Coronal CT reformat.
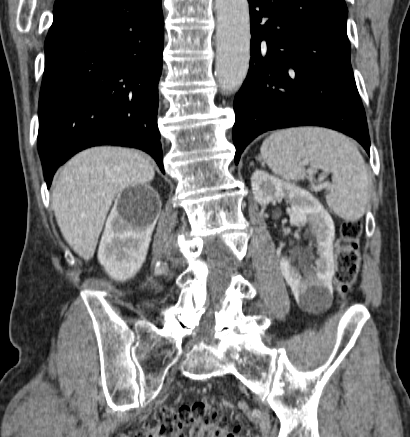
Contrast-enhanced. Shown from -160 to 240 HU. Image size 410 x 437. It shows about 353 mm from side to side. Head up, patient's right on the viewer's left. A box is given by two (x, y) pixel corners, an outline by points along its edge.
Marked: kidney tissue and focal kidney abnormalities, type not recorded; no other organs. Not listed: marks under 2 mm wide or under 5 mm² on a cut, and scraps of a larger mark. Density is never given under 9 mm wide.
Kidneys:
Right kidney tissue: outline (120, 192) (122, 193) (117, 205) (118, 213) (124, 219) (124, 221) (126, 223) (129, 223) (131, 226) (147, 226) (156, 218) (156, 215) (159, 214) (158, 221) (151, 236) (146, 257) (143, 261) (140, 270) (135, 274) (134, 277) (132, 277) (129, 280) (115, 280) (106, 272) (98, 258) (99, 246) (104, 234) (106, 223). Left kidney tissue: outline (257, 169) (262, 169) (266, 172) (269, 172) (273, 176) (277, 176) (280, 179) (283, 179) (289, 183) (295, 183) (302, 188) (308, 190) (316, 197) (324, 208) (328, 211) (330, 216) (333, 218) (335, 225) (335, 239) (333, 243) (335, 268) (335, 275) (333, 278) (333, 294) (324, 286) (310, 286) (303, 293) (300, 294) (299, 301) (294, 298) (291, 288) (287, 284) (281, 270) (281, 256) (286, 256) (290, 260) (290, 262) (298, 268) (300, 274) (303, 277) (305, 274) (305, 272) (310, 272) (312, 270) (312, 267) (315, 265) (315, 260) (317, 257) (317, 243) (315, 236) (308, 225) (305, 225) (298, 228) (291, 224) (290, 205) (285, 200) (274, 199) (266, 207) (263, 207) (257, 202) (251, 190) (251, 176).
39 x 36 mm abnormality of the right kidney, medial upper pole, outline (136, 185) (151, 186) (151, 188) (158, 194) (158, 197) (162, 202) (162, 209) (160, 214) (156, 217) (153, 223) (151, 223) (148, 226) (130, 226) (128, 223) (124, 222) (117, 211) (117, 204) (122, 190) (129, 186); about 10 HU inside, close to water in density, darker than the nearby kidney tissue (about 95 HU). 31 x 26 mm abnormality of the left kidney, lower pole, at (297, 285)-(335, 316); average density 15 HU, close to water in density.
Impression: two marked abnormalities on this image; the largest, on the right, measures 39 x 36 mm.